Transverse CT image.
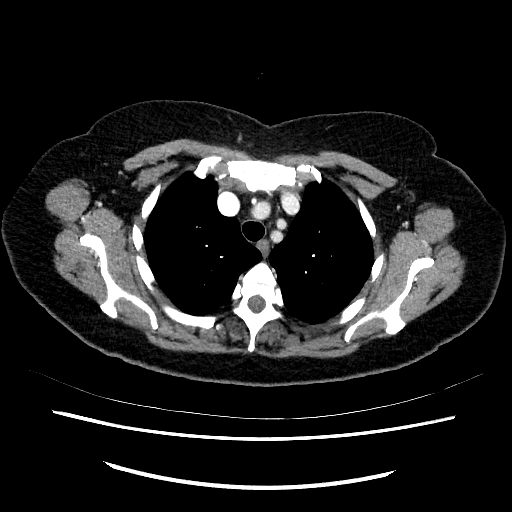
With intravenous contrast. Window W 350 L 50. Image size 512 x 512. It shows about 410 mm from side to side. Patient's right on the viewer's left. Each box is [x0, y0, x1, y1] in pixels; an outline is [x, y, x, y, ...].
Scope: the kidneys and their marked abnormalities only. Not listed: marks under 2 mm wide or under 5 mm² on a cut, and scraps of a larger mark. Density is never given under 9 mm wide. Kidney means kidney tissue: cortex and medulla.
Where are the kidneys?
No kidney is on this slice, which lies roughly 20 cm above the level of the kidneys.
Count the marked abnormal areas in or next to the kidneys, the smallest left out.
None.